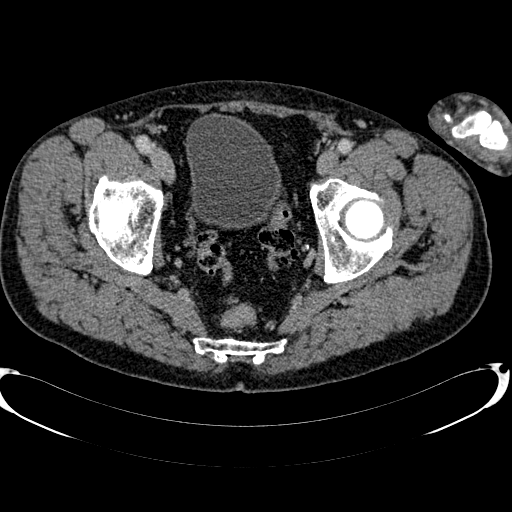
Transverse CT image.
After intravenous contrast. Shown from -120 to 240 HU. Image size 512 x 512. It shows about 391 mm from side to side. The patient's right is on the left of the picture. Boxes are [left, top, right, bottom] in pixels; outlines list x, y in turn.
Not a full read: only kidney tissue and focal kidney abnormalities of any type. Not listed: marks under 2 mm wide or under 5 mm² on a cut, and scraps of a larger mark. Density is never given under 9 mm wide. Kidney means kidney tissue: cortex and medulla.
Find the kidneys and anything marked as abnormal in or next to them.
No kidney is on this slice, which lies roughly 14 cm below the level of the kidneys.